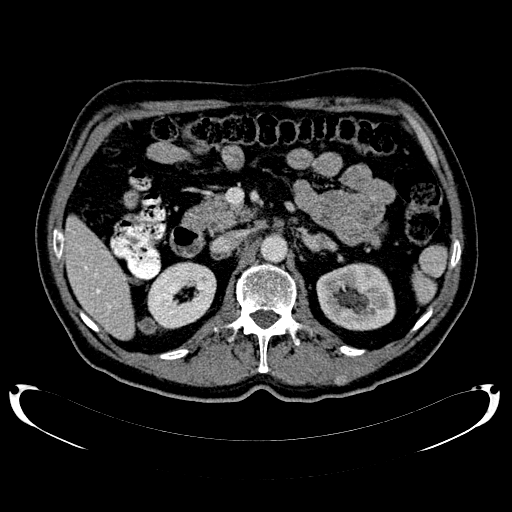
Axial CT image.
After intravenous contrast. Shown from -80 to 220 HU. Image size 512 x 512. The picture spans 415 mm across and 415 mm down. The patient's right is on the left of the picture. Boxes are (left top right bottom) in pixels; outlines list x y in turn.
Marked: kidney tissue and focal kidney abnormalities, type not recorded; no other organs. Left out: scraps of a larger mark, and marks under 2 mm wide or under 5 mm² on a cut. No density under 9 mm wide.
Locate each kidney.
Right kidney tissue: (147 261 219 330). Left kidney (314 262 397 333).
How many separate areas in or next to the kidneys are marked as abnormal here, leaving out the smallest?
None.
No lesion is recorded in either kidney on this cut.